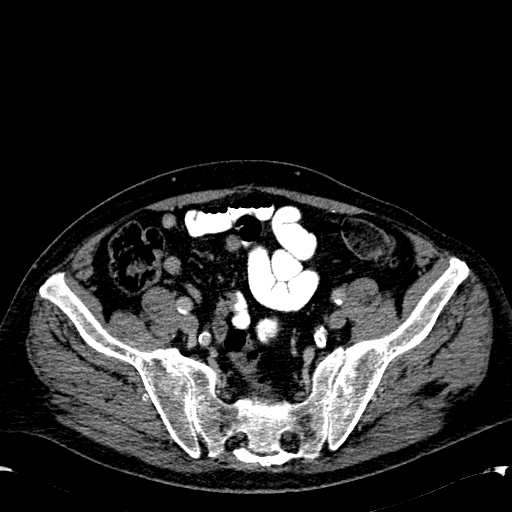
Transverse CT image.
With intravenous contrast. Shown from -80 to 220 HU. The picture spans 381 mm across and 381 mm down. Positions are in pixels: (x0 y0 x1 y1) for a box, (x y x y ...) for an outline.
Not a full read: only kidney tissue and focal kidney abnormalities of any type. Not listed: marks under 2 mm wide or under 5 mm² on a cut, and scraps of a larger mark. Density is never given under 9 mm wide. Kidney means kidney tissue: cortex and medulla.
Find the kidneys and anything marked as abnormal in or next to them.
The slice lies below the level of the kidneys, by about 11 cm; no kidney tissue is cut.